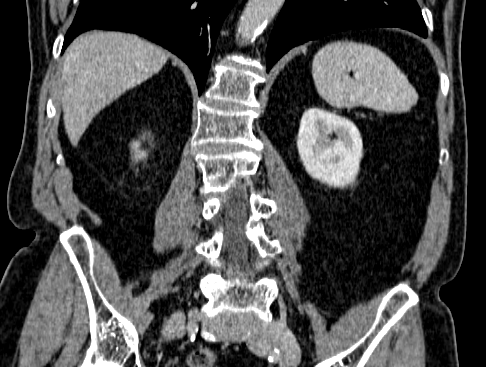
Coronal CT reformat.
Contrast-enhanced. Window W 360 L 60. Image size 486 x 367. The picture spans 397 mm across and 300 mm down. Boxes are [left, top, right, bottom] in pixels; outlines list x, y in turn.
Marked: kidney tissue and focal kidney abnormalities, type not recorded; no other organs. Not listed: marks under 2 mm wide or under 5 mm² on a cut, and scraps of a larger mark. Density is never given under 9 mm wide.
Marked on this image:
Right kidney [130, 139, 149, 162]. Left kidney tissue: [296, 105, 365, 189].
No focal abnormality is marked in either kidney on this image.